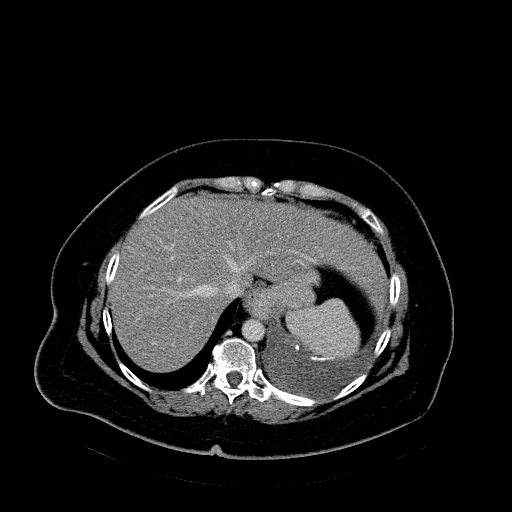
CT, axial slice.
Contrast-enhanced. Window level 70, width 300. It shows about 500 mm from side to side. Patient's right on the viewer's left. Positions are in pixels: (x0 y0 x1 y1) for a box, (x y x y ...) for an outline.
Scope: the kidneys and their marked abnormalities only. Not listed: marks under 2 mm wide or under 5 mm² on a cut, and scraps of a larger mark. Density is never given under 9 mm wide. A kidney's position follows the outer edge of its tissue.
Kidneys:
This slice is about 5 cm above the level of the kidneys and shows no kidney.